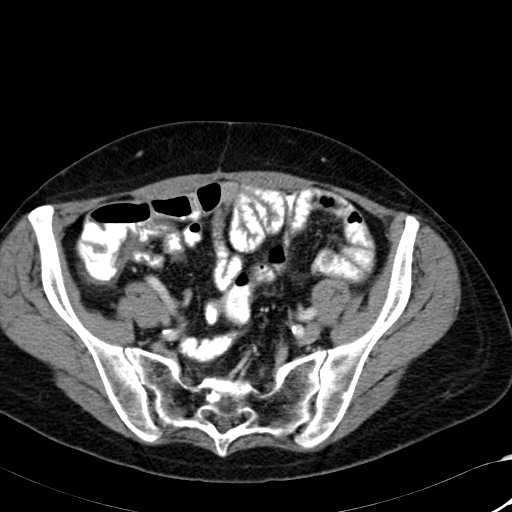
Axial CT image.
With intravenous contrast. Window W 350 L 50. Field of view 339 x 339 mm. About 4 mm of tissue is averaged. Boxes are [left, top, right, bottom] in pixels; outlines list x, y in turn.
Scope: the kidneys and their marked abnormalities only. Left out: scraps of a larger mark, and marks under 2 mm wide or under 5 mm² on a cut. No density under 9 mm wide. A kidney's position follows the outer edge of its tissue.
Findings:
This slice is about 9 cm below the level of the kidney and shows no kidney.